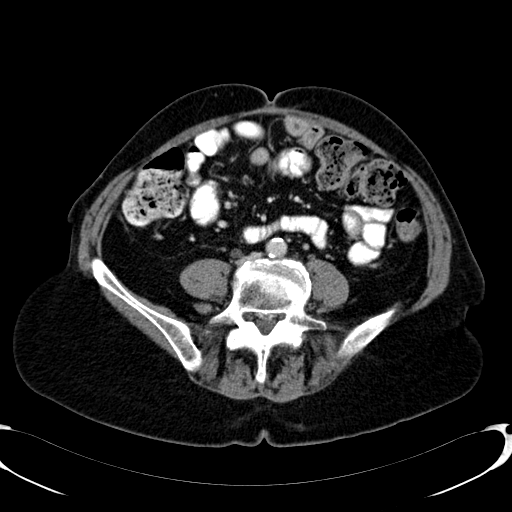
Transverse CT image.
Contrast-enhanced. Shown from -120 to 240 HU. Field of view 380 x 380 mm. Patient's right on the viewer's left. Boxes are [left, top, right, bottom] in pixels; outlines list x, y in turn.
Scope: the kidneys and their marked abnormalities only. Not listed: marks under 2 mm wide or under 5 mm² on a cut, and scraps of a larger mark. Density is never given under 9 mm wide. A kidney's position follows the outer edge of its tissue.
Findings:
No kidney is on this slice, which lies about 3 cm below the level of the kidneys.